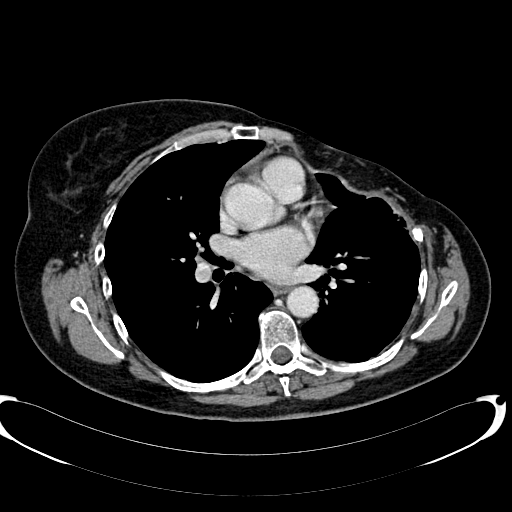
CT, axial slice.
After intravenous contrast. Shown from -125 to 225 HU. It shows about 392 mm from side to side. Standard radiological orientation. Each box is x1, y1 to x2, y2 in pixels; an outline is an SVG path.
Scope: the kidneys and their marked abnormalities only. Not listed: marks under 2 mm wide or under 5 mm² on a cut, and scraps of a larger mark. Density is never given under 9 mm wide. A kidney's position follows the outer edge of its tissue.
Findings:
This slice is about 13 cm above the level of the kidneys and shows no kidney.